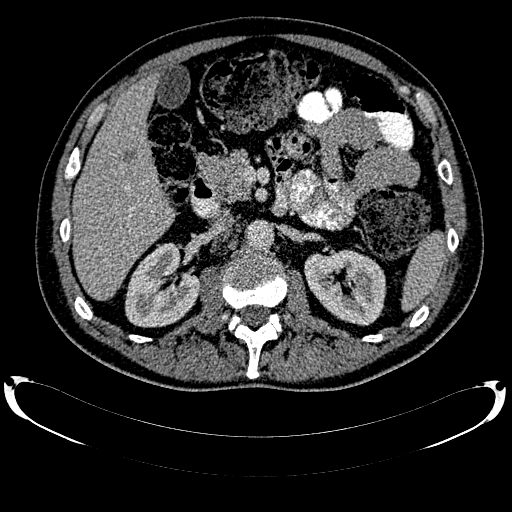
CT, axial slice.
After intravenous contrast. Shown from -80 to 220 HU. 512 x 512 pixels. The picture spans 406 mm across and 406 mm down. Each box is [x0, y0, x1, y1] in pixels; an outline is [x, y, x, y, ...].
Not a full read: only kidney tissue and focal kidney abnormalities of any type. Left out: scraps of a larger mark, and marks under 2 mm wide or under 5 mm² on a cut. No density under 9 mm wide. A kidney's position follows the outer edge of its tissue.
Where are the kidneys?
Right kidney tissue: outline [165, 243, 174, 244, 180, 251, 180, 263, 175, 272, 166, 279, 164, 286, 160, 289, 169, 294, 172, 290, 176, 288, 178, 283, 184, 277, 188, 275, 195, 275, 199, 282, 198, 296, 195, 303, 181, 319, 166, 326, 162, 326, 160, 328, 138, 327, 129, 322, 125, 311, 125, 300, 127, 297, 129, 280, 136, 267, 155, 248]; the slice crosses its interpolar region. Left kidney tissue: outline [344, 250, 352, 250, 356, 253, 369, 258, 376, 263, 384, 273, 384, 307, 381, 309, 377, 319, 370, 325, 357, 325, 351, 322, 347, 322, 344, 319, 340, 319, 336, 314, 326, 307, 314, 293, 311, 286, 307, 284, 304, 272, 306, 259, 307, 260, 312, 255, 321, 255, 331, 258, 337, 253].
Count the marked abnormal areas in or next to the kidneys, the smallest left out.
None.
No focal abnormality is marked in either kidney on this image.